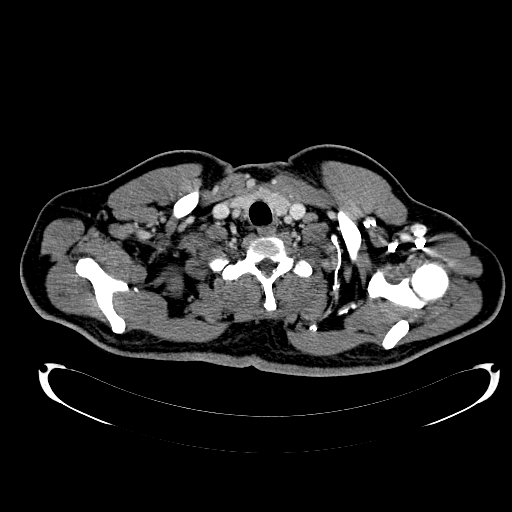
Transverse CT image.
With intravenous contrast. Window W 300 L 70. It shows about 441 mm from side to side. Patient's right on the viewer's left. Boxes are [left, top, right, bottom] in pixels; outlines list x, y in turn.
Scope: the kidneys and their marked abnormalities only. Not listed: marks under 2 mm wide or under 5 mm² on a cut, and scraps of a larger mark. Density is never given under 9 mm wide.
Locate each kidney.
No kidney is on this slice, which lies roughly 25 cm above the level of the kidneys.
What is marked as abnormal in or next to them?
None.